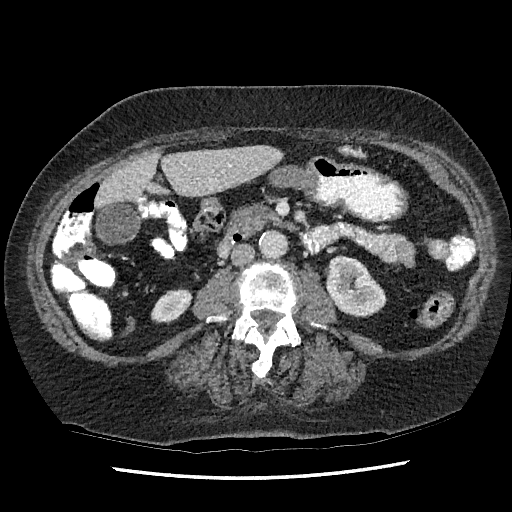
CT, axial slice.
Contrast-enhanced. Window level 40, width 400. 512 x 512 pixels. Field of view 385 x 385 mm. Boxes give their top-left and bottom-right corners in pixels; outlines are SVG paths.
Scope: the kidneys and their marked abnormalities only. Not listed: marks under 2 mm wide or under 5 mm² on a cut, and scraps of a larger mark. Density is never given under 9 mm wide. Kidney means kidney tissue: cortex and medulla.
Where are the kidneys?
Right kidney tissue: outline M178 289H187L192 294V301L188 308L177 318L170 321L158 322L152 318L151 316L152 311L161 297L170 291Z; the slice crosses its lower pole. Left kidney tissue: outline M337 256H347L353 259H357L366 267L368 272L378 283L385 295L384 306L379 311L369 316H354L342 311L336 305L329 293L326 282L328 279V266L331 260Z, cut through its lower pole.
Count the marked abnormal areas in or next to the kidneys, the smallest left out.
None.
No abnormality is recorded in either kidney on this cut.